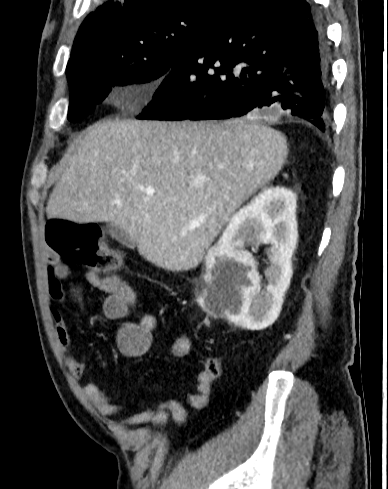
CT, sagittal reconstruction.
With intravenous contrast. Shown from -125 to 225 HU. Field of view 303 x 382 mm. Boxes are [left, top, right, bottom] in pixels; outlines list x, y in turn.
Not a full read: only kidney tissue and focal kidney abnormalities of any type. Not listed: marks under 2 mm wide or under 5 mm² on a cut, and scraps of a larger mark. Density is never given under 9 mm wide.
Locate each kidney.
Right kidney tissue: in two parts, [196, 288, 213, 317] and outline [270, 187, 285, 187, 293, 191, 297, 198, 297, 208, 295, 211, 295, 216, 297, 221, 297, 241, 295, 245, 295, 253, 292, 260, 292, 277, 285, 292, 280, 314, 275, 322, 266, 329, 260, 331, 250, 331, 231, 323, 224, 317, 224, 313, 226, 312, 229, 312, 232, 315, 237, 315, 241, 311, 241, 306, 243, 302, 242, 288, 249, 287, 252, 285, 250, 280, 246, 277, 246, 273, 250, 270, 250, 268, 245, 267, 241, 263, 233, 259, 218, 257, 216, 259, 216, 264, 210, 271, 212, 281, 206, 289, 203, 275, 206, 267, 207, 254, 216, 245, 231, 219, 240, 209, 250, 202, 254, 197, 264, 189].
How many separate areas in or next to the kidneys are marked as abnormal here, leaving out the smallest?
One.
- The right kidney has a lesion of 4.8 x 4.3 cm, anterior lower third, outline [216, 257, 234, 259, 242, 263, 246, 267, 250, 267, 250, 271, 246, 274, 246, 275, 250, 279, 252, 286, 244, 287, 242, 289, 243, 303, 241, 312, 238, 315, 234, 316, 227, 312, 224, 314, 223, 318, 215, 318, 205, 308, 204, 299, 207, 295, 206, 289, 212, 279, 210, 270, 217, 261]; average density 25 HU, hypodense to the adjacent parenchyma (140 HU).